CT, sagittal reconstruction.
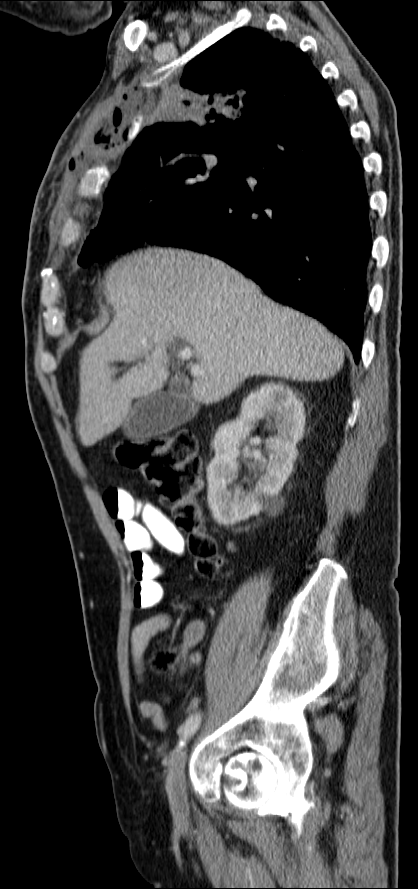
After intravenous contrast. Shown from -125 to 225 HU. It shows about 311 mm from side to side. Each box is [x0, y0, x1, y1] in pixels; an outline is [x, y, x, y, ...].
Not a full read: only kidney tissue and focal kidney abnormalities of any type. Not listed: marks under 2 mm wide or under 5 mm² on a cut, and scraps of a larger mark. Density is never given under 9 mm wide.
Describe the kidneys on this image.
Right kidney tissue: outline [266, 383, 284, 383, 288, 385, 300, 397, 306, 414, 305, 432, 303, 438, 297, 447, 297, 457, 293, 471, 282, 488, 280, 494, 271, 496, 261, 503, 264, 512, 260, 512, 257, 515, 252, 515, 247, 520, 237, 522, 235, 524, 219, 524, 212, 517, 209, 501, 207, 498, 207, 470, 210, 461, 215, 454, 215, 452, 212, 449, 211, 444, 218, 429, 223, 422, 232, 421, 239, 416, 239, 412, 244, 398, 261, 385].
The right kidney has a lesion of 18 by 16 mm, posterior lower pole, outline [276, 494, 282, 495, 285, 498, 286, 504, 282, 510, 275, 516, 268, 516, 264, 511, 261, 502, 265, 498]; average density 20 HU, near water density, lower than the kidney tissue beside it (about 100 HU).